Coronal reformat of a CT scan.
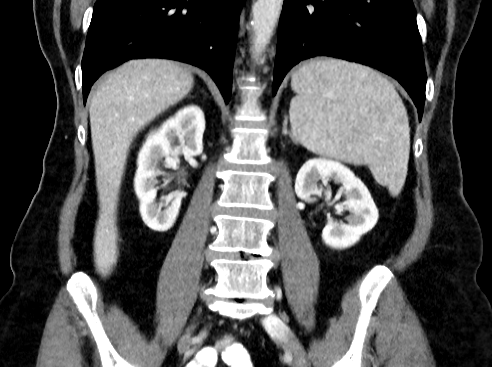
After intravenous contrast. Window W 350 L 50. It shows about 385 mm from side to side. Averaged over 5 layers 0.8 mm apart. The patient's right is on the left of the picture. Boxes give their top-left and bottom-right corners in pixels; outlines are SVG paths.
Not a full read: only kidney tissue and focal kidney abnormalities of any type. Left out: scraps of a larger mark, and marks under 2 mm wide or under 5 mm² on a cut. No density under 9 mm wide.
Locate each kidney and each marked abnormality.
Right kidney x1=132 y1=104 x2=207 y2=234. Left kidney x1=293 y1=156 x2=381 y2=251.
No focal abnormality is marked in either kidney on this image.